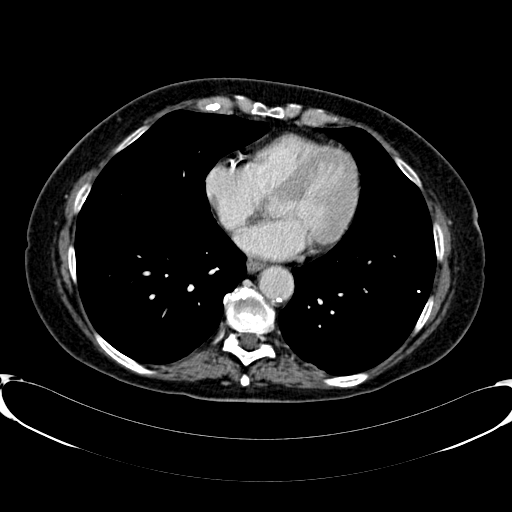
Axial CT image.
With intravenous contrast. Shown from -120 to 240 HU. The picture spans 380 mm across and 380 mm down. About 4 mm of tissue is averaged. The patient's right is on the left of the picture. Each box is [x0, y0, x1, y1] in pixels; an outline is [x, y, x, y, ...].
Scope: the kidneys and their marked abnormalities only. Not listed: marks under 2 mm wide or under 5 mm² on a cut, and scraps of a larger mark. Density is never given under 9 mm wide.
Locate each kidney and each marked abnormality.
No kidney is on this slice, which lies about 12 cm above the level of the kidney.